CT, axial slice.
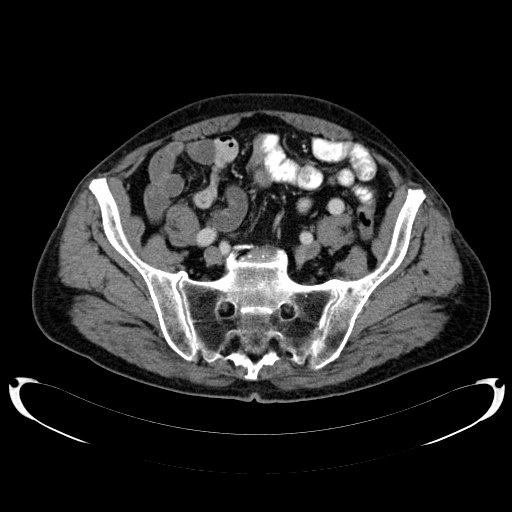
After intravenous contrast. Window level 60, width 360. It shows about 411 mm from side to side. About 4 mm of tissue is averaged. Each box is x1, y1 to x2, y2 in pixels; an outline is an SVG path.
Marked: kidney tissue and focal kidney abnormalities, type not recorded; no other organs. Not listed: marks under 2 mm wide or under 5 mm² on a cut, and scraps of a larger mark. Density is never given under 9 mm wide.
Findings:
No kidney is on this slice, which lies roughly 7 cm below the level of the kidneys.